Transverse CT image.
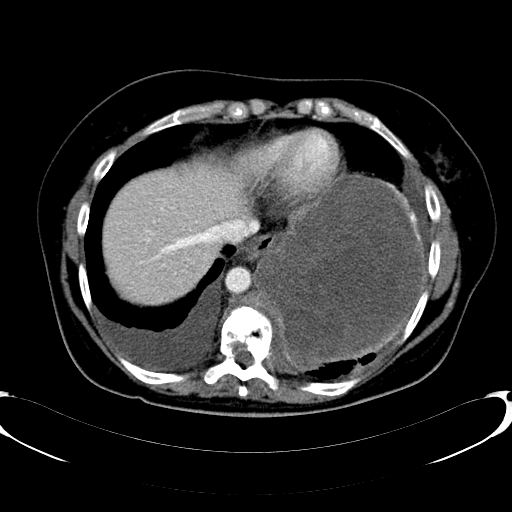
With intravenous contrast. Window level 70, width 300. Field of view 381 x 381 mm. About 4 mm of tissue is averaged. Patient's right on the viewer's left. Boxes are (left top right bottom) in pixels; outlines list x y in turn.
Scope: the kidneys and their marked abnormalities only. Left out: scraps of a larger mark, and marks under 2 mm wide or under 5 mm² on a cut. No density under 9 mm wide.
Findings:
The slice lies above the level of the kidneys, by about 4 cm; no kidney tissue is cut.